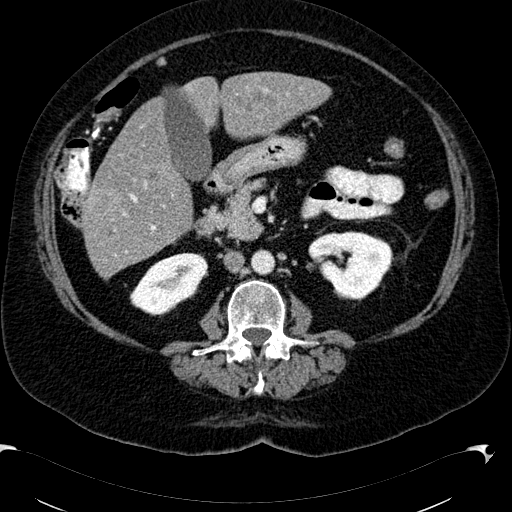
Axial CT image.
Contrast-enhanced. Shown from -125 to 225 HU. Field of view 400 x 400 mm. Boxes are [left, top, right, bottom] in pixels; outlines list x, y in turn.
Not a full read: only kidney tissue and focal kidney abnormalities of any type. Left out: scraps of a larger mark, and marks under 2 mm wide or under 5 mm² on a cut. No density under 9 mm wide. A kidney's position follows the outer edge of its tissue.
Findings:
Right kidney tissue: outline [183, 253, 200, 255, 206, 262, 206, 275, 202, 277, 200, 283, 197, 285, 195, 293, 191, 297, 185, 298, 183, 301, 179, 302, 165, 314, 150, 314, 149, 312, 138, 307, 133, 301, 133, 293, 136, 290, 143, 276, 148, 272, 148, 270, 157, 262], cut through its lower pole. Left kidney tissue: outline [349, 232, 367, 234, 368, 236, 387, 243, 391, 249, 391, 266, 390, 264, 388, 270, 381, 277, 379, 284, 370, 293, 368, 293, 365, 297, 362, 298, 351, 298, 342, 296, 338, 293, 333, 284, 326, 279, 321, 273, 321, 264, 323, 262, 330, 262, 331, 264, 337, 266, 341, 270, 347, 269, 351, 264, 349, 259, 351, 258, 352, 254, 350, 252, 333, 252, 329, 255, 326, 255, 321, 261, 314, 259, 309, 254, 309, 246, 317, 238, 325, 236, 326, 234, 342, 234].
No abnormality is recorded in either kidney on this cut.